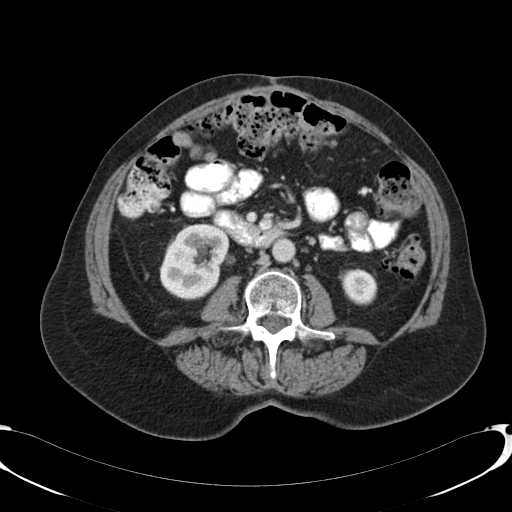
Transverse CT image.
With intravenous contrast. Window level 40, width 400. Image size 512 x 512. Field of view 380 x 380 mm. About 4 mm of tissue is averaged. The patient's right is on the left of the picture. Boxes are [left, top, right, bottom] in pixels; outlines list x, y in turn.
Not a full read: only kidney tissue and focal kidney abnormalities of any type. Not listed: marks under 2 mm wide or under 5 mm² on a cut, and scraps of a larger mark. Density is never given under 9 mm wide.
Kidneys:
The right renal parenchyma is at [158, 222, 231, 302]. Left kidney [340, 267, 379, 307]; the slice crosses its lower third.
No focal abnormality is marked in either kidney on this image.